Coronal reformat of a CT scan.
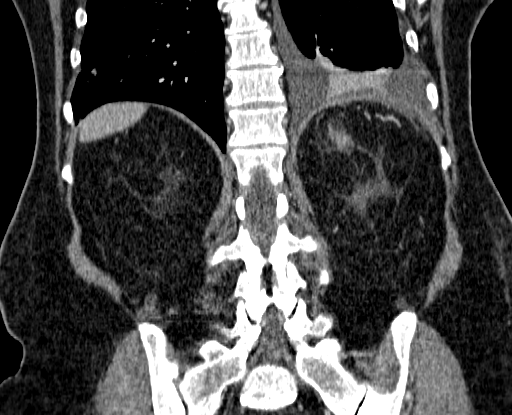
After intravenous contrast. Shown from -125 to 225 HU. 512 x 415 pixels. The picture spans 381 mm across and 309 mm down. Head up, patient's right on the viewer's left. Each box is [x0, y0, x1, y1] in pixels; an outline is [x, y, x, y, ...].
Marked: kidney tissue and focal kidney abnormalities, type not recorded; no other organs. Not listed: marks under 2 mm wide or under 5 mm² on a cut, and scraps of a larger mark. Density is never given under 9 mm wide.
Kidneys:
The right kidney is not seen on this cut. Left kidney [358, 187, 376, 203].
| Finding | Site and notes | Size | Density | Location |
|---|---|---|---|---|
| mass next to the left kidney | seen only at its margin on this cut; more likely adrenal than renal | - | - | [331, 132, 347, 140] |